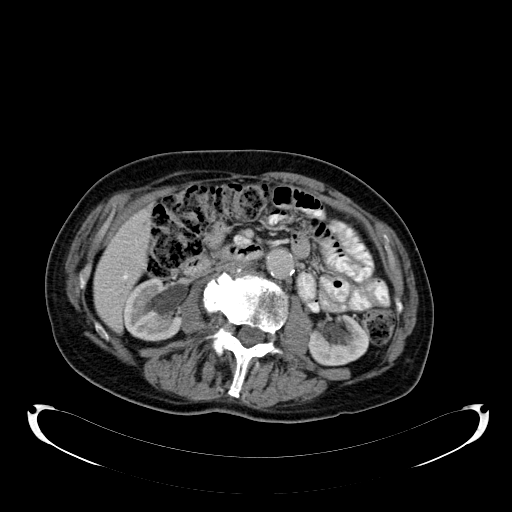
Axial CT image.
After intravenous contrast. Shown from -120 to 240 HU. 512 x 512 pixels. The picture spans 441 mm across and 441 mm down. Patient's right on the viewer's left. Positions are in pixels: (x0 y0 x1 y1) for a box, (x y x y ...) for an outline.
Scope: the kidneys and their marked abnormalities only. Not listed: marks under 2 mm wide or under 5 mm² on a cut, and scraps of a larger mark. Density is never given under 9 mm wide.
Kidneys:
Right kidney tissue: outline (153 277 158 277 163 281 164 289 153 299 150 304 149 309 151 311 157 312 161 317 181 318 181 327 179 331 175 334 175 336 166 340 151 341 139 339 132 336 124 325 125 304 127 303 131 291 139 284 148 281), at the level of its interpolar region. Left kidney tissue: outline (342 316 352 317 366 330 366 333 369 336 369 346 367 352 358 360 347 363 346 365 320 365 312 358 309 351 309 341 311 334 314 331 319 331 332 344 343 344 345 342 345 344 346 337 348 335 347 328 342 319 340 322 337 322 337 319).
The left kidney shows no marked focal lesion here.